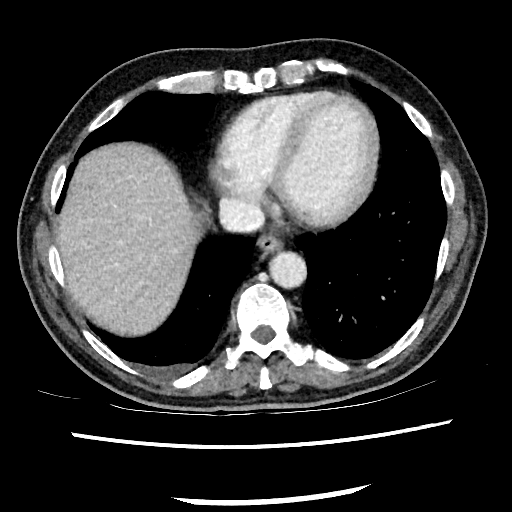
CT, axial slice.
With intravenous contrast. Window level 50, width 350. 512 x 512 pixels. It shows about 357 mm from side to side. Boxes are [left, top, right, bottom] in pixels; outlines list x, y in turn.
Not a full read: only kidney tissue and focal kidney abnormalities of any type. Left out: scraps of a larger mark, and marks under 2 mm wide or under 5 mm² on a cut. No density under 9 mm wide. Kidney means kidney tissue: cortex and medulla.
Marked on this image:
No kidney is on this slice, which lies roughly 6 cm above the level of the kidneys.